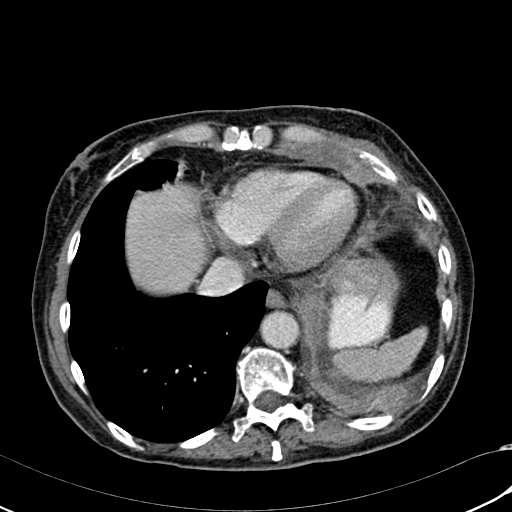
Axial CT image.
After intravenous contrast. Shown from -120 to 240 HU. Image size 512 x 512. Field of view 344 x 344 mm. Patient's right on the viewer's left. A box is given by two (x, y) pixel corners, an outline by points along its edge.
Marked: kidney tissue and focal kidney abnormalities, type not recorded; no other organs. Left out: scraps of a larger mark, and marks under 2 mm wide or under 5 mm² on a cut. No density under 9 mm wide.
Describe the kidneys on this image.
The slice lies above the level of the kidneys, by about 5 cm; no kidney tissue is cut.